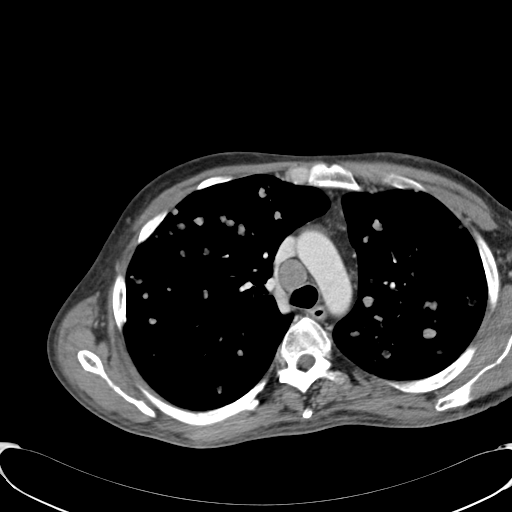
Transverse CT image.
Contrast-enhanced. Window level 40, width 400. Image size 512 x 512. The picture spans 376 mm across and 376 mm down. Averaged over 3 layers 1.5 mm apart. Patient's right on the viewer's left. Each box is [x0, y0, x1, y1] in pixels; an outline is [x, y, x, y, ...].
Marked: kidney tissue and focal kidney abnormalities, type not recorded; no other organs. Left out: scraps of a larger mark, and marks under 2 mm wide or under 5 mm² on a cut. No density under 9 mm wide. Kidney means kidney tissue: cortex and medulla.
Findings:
No kidney is on this slice, which lies roughly 18 cm above the level of the kidneys.